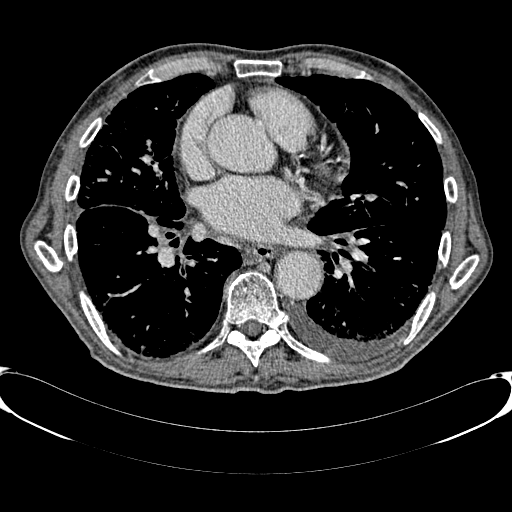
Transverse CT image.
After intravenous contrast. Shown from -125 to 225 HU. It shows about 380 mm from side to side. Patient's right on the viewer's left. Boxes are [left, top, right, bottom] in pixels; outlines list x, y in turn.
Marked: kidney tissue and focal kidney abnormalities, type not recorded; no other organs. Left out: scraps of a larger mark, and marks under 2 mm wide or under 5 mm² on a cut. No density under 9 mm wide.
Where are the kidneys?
This slice is roughly 10 cm above the level of the kidneys and shows no kidney.
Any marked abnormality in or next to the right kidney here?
No.
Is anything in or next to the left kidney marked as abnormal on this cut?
No.